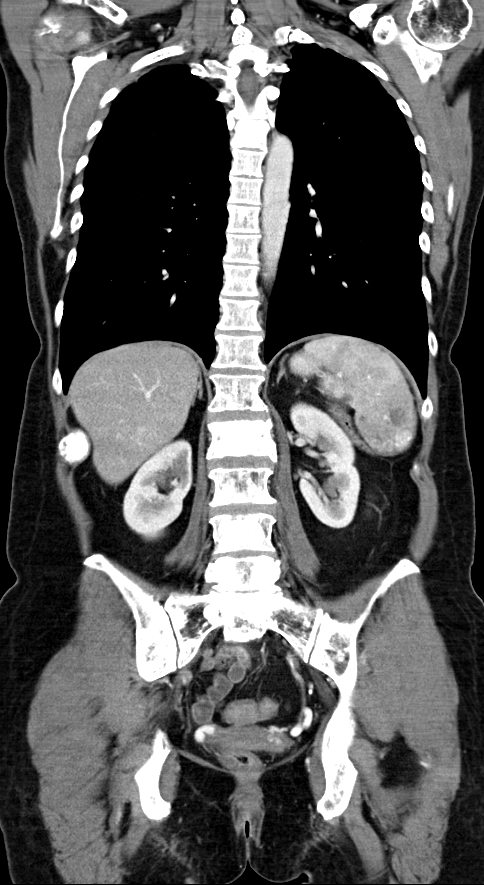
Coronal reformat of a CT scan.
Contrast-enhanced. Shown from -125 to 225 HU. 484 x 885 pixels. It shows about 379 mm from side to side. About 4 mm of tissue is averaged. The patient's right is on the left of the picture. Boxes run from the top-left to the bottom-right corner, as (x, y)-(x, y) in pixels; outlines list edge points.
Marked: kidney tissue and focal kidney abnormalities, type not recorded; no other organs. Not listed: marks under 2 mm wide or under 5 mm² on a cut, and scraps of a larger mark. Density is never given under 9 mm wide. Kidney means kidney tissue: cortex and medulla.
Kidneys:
Right kidney tissue: outline (182, 441) (187, 442) (191, 447) (192, 479) (188, 493) (184, 497) (182, 502) (182, 510) (177, 518) (162, 533) (158, 535) (141, 534) (131, 526) (124, 516) (123, 505) (126, 494) (135, 476) (145, 463) (154, 455) (172, 444). Left kidney tissue: outline (300, 406) (306, 406) (327, 415) (342, 429) (350, 439) (353, 449) (354, 465) (359, 474) (360, 491) (352, 520) (343, 528) (334, 528) (321, 522) (312, 511) (301, 491) (300, 483) (301, 480) (305, 479) (316, 488) (319, 496) (322, 499) (326, 500) (328, 498) (324, 495) (321, 487) (333, 476) (334, 474) (327, 461) (329, 458) (329, 454) (326, 450) (327, 446) (317, 440) (311, 440) (301, 434) (294, 427) (294, 423) (291, 416) (295, 409).
No focal abnormality is marked in either kidney on this image.